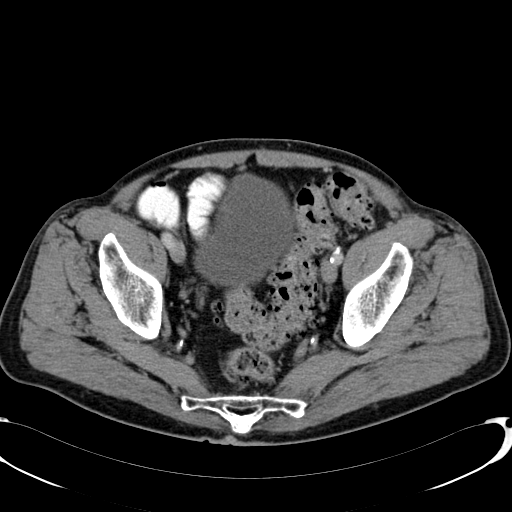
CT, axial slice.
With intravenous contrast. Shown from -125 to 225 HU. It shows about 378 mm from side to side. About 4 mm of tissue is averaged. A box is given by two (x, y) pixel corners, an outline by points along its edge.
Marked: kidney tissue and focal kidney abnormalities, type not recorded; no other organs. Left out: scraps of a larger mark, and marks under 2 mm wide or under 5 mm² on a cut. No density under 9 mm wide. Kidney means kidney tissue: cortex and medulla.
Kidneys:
No kidney is on this slice, which lies about 9 cm below the level of the kidneys.